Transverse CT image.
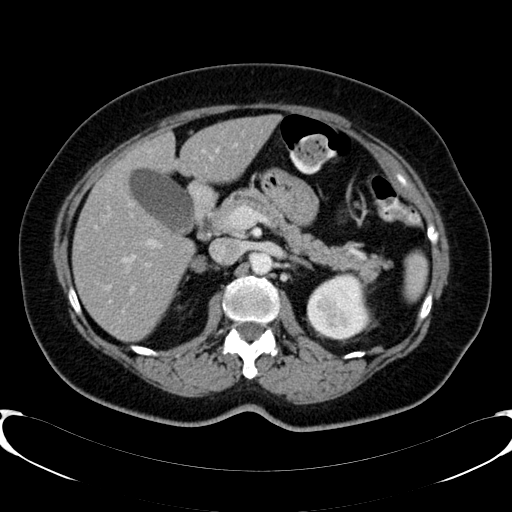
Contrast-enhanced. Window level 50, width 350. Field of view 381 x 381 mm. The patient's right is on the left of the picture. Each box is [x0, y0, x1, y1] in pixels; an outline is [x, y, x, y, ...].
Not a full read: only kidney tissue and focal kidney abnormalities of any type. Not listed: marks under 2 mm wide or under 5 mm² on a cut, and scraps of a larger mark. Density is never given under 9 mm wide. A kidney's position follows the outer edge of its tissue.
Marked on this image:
This cut lies at the very end of the right kidney. Left kidney tissue: [305, 273, 370, 342]; the slice crosses its upper pole.
The left kidney shows no marked abnormality here.